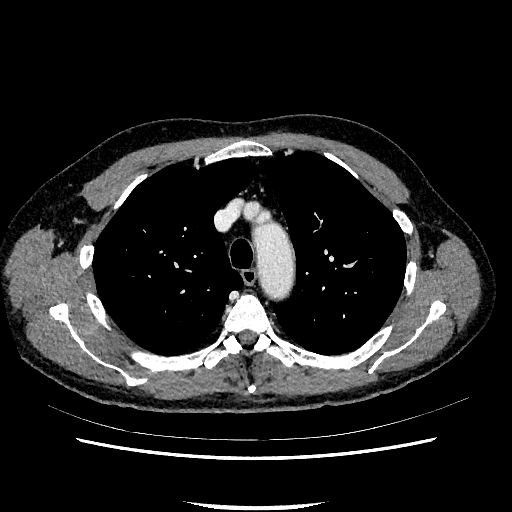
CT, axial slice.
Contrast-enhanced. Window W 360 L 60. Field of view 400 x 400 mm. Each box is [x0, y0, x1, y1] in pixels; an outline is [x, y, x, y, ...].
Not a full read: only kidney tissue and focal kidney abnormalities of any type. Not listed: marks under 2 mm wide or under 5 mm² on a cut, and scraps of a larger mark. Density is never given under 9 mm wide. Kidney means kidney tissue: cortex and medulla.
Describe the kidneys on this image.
This slice is about 20 cm above the level of the kidneys and shows no kidney.